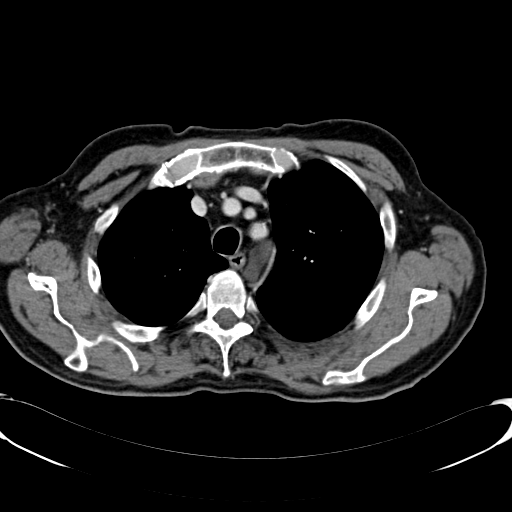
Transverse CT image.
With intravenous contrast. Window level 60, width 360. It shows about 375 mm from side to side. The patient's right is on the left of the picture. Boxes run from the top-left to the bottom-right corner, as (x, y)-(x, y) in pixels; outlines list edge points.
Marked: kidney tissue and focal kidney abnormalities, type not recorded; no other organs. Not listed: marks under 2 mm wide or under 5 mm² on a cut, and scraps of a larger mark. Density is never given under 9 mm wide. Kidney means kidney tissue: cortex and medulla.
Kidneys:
The slice lies above the level of the kidneys, by about 22 cm; no kidney tissue is cut.